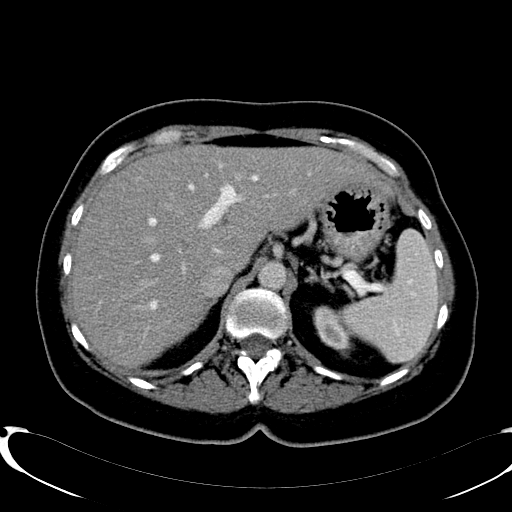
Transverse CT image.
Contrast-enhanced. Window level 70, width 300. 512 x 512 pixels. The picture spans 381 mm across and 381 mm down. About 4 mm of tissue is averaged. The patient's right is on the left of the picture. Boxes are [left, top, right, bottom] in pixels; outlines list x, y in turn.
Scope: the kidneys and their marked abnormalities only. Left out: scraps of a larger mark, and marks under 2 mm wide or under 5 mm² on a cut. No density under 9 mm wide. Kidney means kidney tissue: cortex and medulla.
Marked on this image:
The right kidney is not seen on this cut. Left kidney tissue: outline [321, 306, 332, 309, 339, 317, 340, 323, 343, 325, 344, 330, 347, 332, 349, 336, 349, 347, 347, 349, 340, 351, 339, 349, 329, 347, 318, 336, 316, 326, 314, 325, 314, 310, 320, 308], at the level of its upper pole.
No abnormality is recorded in the left kidney on this cut.